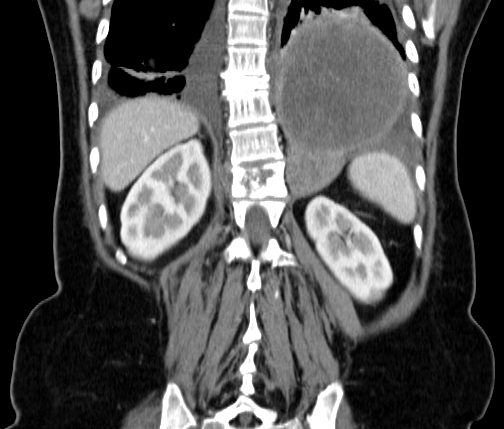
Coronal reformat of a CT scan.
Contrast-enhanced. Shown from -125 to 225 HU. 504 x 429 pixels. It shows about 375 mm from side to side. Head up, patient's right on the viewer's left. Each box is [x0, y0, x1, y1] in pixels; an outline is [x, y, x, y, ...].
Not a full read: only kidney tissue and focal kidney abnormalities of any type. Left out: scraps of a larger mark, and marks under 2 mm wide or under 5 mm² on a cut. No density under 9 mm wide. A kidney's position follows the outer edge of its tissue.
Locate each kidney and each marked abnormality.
Right kidney tissue: [118, 138, 214, 263]. Left kidney tissue: [304, 194, 394, 304].
No focal abnormality is marked in either kidney on this image.